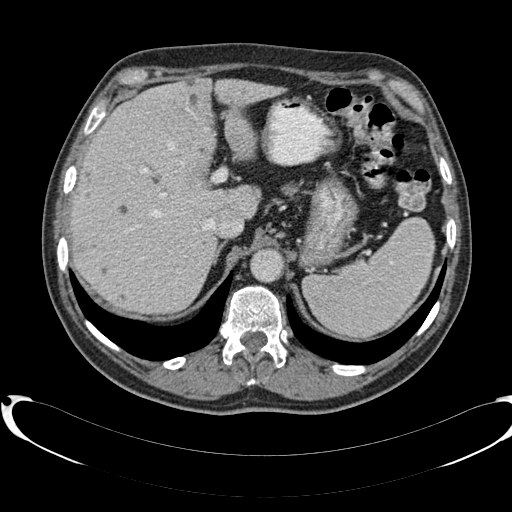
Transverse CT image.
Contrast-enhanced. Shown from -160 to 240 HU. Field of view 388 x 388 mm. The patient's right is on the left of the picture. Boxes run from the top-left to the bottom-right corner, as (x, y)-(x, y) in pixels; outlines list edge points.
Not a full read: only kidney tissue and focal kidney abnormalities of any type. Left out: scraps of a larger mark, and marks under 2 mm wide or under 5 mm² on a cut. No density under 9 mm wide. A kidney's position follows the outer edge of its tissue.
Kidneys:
No kidney is on this slice, which lies roughly 3 cm above the level of the kidneys.